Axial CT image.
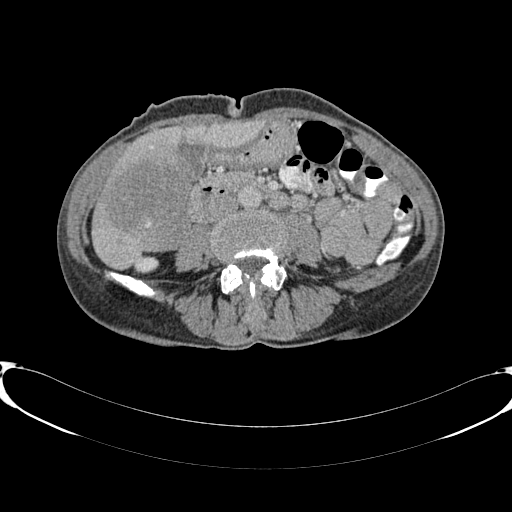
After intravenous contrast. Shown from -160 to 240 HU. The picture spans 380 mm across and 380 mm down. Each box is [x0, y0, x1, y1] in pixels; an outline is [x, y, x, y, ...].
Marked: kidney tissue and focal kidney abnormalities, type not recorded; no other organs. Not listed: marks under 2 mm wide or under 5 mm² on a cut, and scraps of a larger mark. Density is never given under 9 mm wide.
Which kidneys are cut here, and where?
Right kidney tissue: outline [147, 256, 156, 257, 159, 260, 159, 267, 155, 271, 152, 272, 137, 273, 135, 271, 135, 266, 141, 259, 141, 257, 146, 257], cut through its lower pole. The left kidney ends at about this level.
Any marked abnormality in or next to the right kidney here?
No. The right kidney shows no marked focal abnormality here.
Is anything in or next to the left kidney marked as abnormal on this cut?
No.